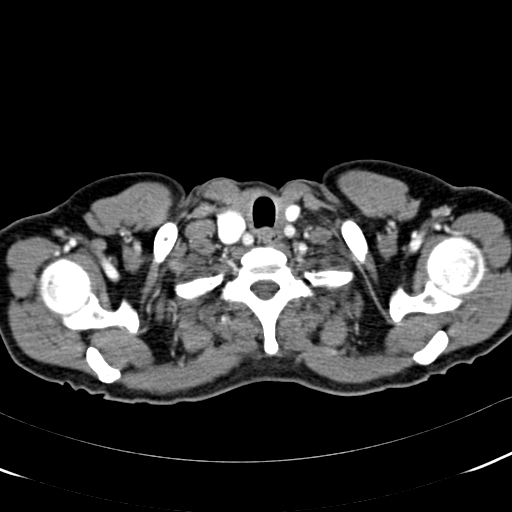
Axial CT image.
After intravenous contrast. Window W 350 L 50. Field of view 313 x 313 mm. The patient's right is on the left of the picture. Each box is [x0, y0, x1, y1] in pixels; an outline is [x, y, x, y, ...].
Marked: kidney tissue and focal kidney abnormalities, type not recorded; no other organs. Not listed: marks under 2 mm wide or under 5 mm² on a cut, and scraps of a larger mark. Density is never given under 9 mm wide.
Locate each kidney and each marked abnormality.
No kidney is on this slice, which lies roughly 23 cm above the level of the kidneys.